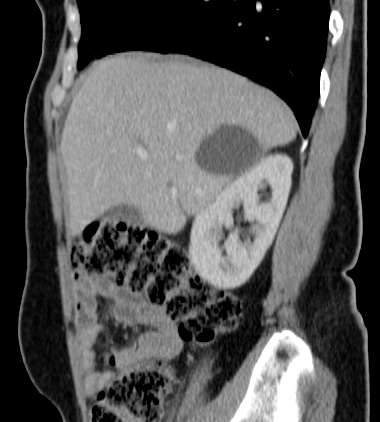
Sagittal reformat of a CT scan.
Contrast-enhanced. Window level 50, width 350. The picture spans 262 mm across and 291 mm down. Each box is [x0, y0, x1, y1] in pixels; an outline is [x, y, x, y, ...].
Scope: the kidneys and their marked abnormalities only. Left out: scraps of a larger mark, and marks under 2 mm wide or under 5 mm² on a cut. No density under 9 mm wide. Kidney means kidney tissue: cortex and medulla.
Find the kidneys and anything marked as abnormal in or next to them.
Right kidney [188, 153, 295, 291].
No focal abnormality is marked in the right kidney on this image.